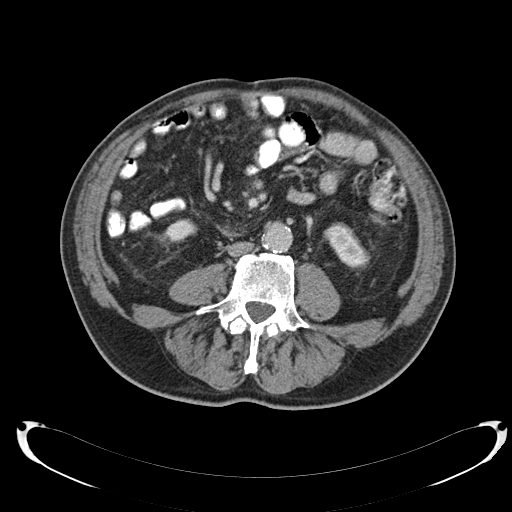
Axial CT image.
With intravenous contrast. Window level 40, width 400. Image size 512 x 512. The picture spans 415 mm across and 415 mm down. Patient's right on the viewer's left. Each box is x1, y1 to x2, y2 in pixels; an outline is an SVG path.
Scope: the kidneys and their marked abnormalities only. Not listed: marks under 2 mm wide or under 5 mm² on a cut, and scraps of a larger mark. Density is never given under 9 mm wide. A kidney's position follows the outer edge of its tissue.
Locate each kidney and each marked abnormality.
Right kidney tissue: outline M181 220L190 221L194 225L195 228L194 232L184 238L178 239L175 241H169L165 239L164 233L170 225L175 221H180Z, cut through its lower third. Left kidney tissue: outline M334 223H342L343 225L352 229L354 235L359 239L361 246L370 255V263L368 268H350L349 266L341 262V260L338 258L331 245L324 239L323 236L324 231Z, cut through its lower third.
No focal abnormality is marked in either kidney on this image.